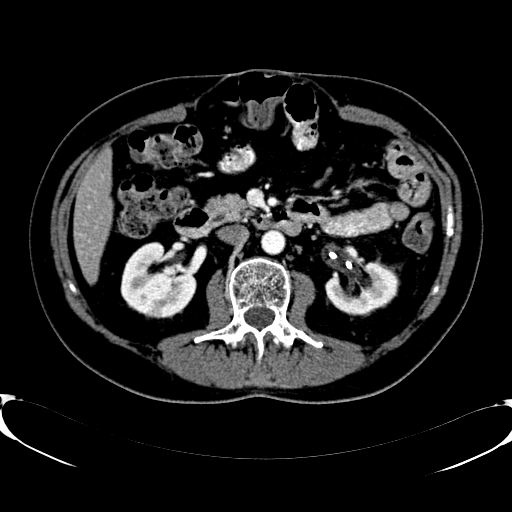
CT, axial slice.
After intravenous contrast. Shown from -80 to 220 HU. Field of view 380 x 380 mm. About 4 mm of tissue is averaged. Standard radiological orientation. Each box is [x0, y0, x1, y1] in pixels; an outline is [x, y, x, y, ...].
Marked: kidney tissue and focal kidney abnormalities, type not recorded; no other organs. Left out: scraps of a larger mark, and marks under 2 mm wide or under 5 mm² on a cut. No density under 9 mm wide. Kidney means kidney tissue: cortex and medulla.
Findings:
Right kidney tissue: outline [154, 242, 158, 242, 162, 245, 163, 257, 162, 260, 155, 261, 151, 264, 148, 268, 149, 274, 167, 274, 171, 278, 173, 278, 174, 276, 191, 274, 195, 280, 195, 291, 193, 298, 187, 304, 185, 309, 177, 314, 172, 315, 171, 317, 155, 317, 154, 315, 139, 313, 138, 311, 128, 305, 127, 301, 124, 299, 121, 292, 121, 284, 125, 270, 125, 265, 127, 264, 133, 253, 138, 251, 144, 245]; the slice crosses its middle third. Left kidney tissue: outline [371, 261, 379, 261, 382, 265, 391, 269, 399, 279, 399, 286, 397, 287, 397, 294, 395, 298, 387, 306, 381, 307, 380, 309, 374, 310, 371, 313, 364, 315, 348, 314, 335, 307, 329, 299, 329, 297, 327, 296, 326, 283, 330, 279, 338, 278, 340, 280, 341, 286, 344, 288, 347, 294, 352, 296, 357, 296, 361, 293, 361, 291, 364, 288, 367, 288, 371, 285, 372, 280, 366, 274, 364, 269, 365, 264, 370, 263], cut through its middle third.
No abnormality is recorded in either kidney on this cut.